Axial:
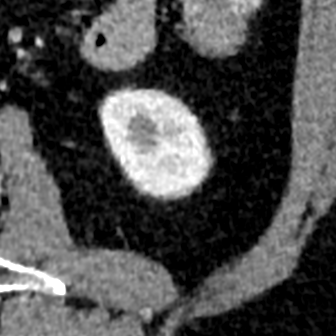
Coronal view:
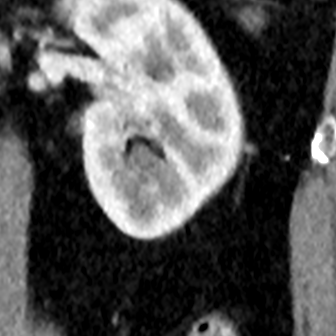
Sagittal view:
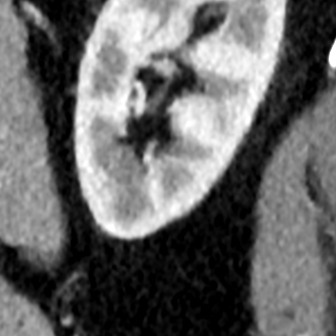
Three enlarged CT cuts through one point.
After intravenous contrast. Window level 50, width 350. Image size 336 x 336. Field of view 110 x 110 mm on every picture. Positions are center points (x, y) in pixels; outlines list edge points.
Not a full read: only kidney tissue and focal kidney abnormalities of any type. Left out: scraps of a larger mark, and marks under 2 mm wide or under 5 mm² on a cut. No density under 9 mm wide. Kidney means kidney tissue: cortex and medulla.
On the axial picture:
Left kidney tissue: outline (123, 89) (157, 90) (165, 92) (168, 96) (181, 101) (182, 104) (199, 119) (204, 133) (204, 141) (208, 144) (208, 149) (211, 154) (211, 165) (208, 174) (202, 179) (201, 184) (194, 187) (190, 193) (169, 195) (166, 199) (159, 199) (156, 195) (142, 193) (132, 181) (126, 177) (121, 164) (114, 156) (111, 145) (106, 140) (104, 127) (101, 124) (101, 106) (105, 103) (105, 99) (113, 92), cut through its lower third.
- 0.8 x 0.6 cm abnormality of the left kidney, at center (142, 124).
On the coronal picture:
Left kidney tissue: outline (66, 0) (175, 0) (179, 2) (201, 26) (234, 88) (243, 119) (242, 152) (237, 165) (226, 182) (191, 219) (177, 230) (159, 240) (136, 241) (122, 232) (114, 225) (113, 221) (98, 204) (96, 197) (90, 189) (87, 172) (83, 166) (82, 119) (86, 110) (96, 100) (114, 97) (116, 94) (112, 91) (113, 83) (111, 71) (108, 66) (94, 49) (83, 43) (72, 31) (65, 18) (62, 6).
Abnormality of the left kidney, lower third, 0.7 x 0.4 cm, at center (142, 208).
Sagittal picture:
Left kidney tissue: outline (108, 0) (287, 0) (283, 17) (283, 33) (281, 36) (281, 48) (278, 61) (274, 66) (270, 83) (265, 90) (260, 105) (254, 113) (251, 126) (245, 134) (242, 143) (237, 148) (219, 178) (197, 204) (186, 214) (137, 241) (121, 241) (110, 238) (98, 228) (81, 191) (80, 176) (74, 151) (74, 119) (78, 106) (80, 64) (92, 28) (96, 24) (99, 14) (cut off by the picture's edge).
Abnormality of the left kidney, lower third, 0.6 x 0.4 cm, at center (125, 208).
The abnormality at center (142, 124) (axial), center (142, 208) (coronal) and center (125, 208) (sagittal) is one and the same: left kidney, lower third, transverse 7 mm, AP 6 mm, craniocaudal 5 mm.